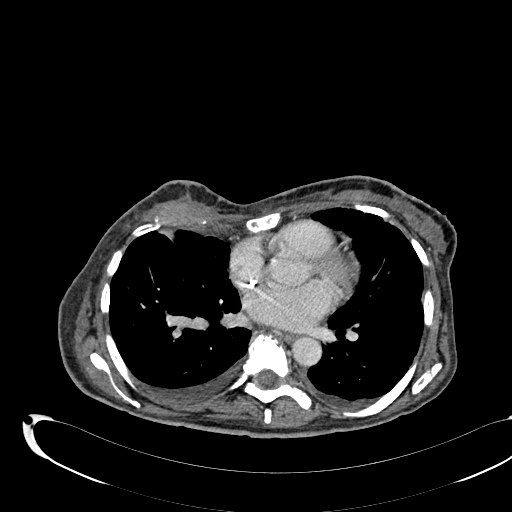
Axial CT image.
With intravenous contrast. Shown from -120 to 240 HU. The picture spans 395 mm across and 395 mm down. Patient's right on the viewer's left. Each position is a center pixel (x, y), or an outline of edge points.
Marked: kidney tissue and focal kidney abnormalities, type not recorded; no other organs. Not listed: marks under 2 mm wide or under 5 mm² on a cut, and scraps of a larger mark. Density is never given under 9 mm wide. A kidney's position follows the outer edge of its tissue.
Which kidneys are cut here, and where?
No kidney is on this slice, which lies about 9 cm above the level of the kidneys.
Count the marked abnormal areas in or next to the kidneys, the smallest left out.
None.